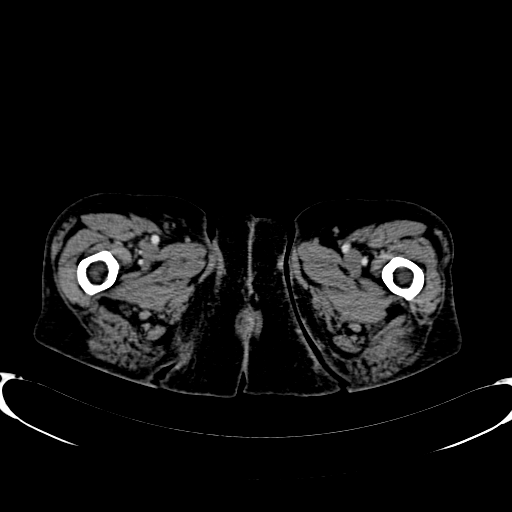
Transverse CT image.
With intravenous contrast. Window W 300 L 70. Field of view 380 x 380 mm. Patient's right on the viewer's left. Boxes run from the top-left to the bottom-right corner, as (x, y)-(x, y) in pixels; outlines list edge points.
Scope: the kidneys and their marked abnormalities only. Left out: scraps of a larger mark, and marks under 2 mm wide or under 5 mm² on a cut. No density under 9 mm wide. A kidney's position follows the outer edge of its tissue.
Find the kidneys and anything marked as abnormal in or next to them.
No kidney is on this slice, which lies about 21 cm below the level of the kidney.